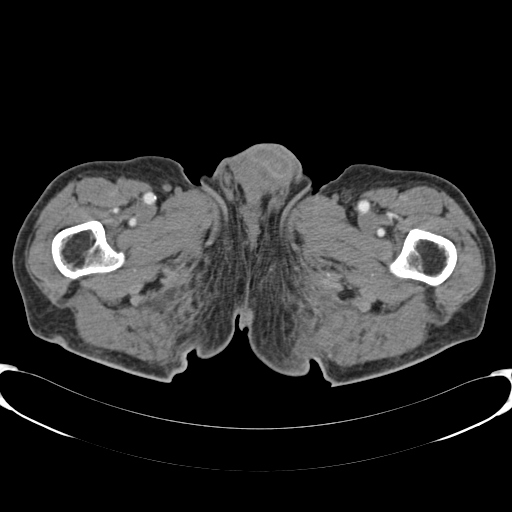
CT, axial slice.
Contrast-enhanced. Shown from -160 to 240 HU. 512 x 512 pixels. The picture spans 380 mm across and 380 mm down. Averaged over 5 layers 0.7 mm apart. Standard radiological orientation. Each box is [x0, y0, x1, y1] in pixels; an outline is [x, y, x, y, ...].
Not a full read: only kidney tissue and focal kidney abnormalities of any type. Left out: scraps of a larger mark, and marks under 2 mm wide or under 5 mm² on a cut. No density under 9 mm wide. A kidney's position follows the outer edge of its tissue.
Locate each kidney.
No kidney is on this slice, which lies roughly 27 cm below the level of the kidneys.
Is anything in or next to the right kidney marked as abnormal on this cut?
No.
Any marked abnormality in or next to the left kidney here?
No.